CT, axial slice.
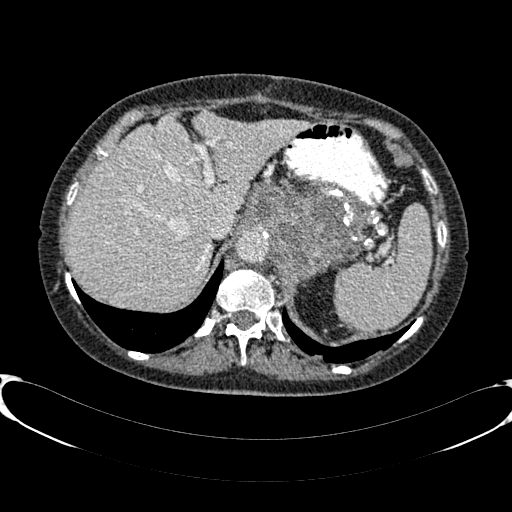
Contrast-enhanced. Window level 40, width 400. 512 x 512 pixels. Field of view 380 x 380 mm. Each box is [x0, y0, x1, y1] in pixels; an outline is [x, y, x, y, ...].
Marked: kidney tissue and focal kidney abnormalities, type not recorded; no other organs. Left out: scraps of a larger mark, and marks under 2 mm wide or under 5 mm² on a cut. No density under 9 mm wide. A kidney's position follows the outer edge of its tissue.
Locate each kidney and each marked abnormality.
The slice lies above the level of the kidney, by about 5 cm; no kidney tissue is cut.